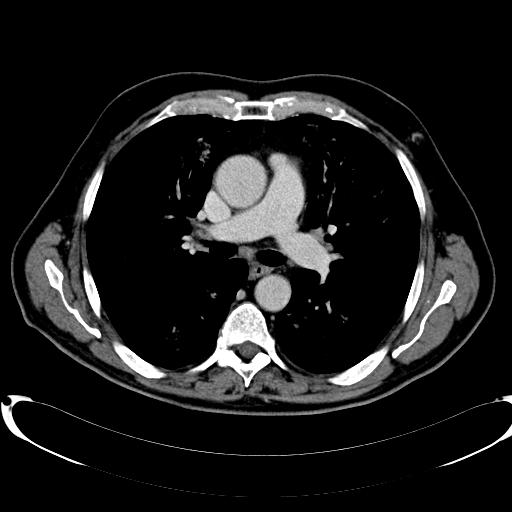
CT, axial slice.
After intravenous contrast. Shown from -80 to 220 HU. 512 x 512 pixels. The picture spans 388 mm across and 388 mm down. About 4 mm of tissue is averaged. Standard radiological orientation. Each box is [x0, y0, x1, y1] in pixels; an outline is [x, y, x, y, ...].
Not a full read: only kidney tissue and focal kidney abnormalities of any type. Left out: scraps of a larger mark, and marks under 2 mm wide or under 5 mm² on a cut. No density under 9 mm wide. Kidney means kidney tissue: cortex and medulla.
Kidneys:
The slice lies above the level of the kidneys, by about 18 cm; no kidney tissue is cut.